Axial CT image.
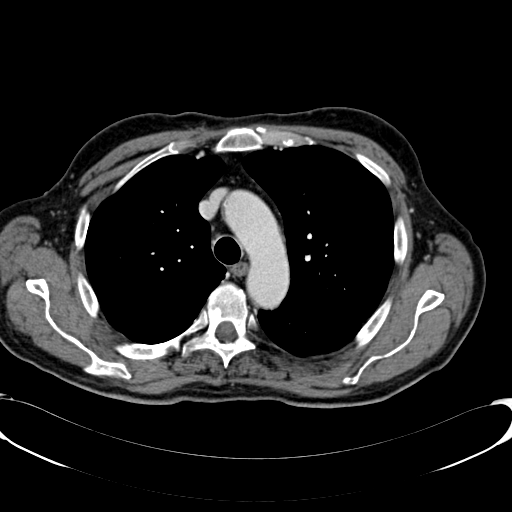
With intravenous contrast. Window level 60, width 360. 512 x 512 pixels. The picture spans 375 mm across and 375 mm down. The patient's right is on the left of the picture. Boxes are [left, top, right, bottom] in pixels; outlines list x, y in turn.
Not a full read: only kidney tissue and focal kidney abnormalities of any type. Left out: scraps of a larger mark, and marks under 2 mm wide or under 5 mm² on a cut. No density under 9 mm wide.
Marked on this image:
This slice is roughly 20 cm above the level of the kidneys and shows no kidney.